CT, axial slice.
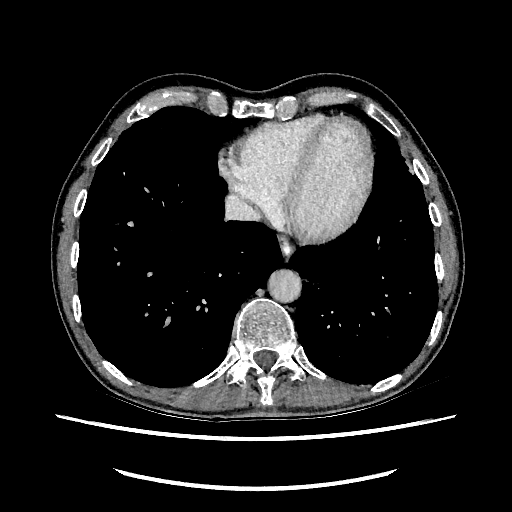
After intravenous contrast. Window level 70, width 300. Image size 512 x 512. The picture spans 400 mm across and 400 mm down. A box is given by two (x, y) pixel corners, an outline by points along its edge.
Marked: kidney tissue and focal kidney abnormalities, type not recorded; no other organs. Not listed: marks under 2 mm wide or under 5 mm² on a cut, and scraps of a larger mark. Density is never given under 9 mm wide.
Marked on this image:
No kidney is on this slice, which lies roughly 4 cm above the level of the kidneys.